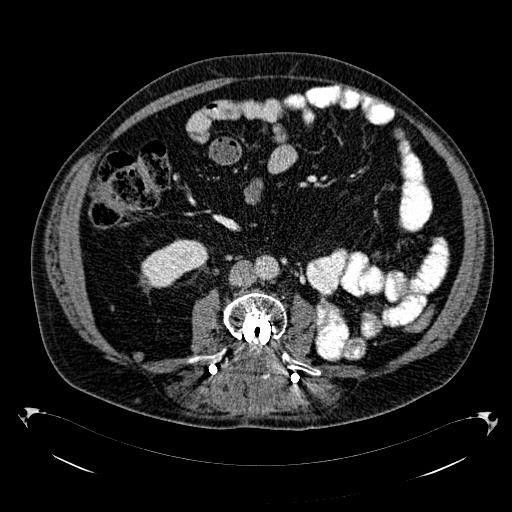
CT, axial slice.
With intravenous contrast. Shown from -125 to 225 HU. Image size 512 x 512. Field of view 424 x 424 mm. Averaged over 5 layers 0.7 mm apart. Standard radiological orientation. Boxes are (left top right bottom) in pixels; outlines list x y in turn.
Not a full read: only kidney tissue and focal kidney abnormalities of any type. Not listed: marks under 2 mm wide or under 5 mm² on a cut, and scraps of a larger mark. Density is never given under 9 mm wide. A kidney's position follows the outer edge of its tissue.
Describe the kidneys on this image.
Right kidney tissue: (141 239 208 288), cut through its lower pole. The left kidney is not seen on this cut.
No lesion is recorded in the right kidney on this cut.